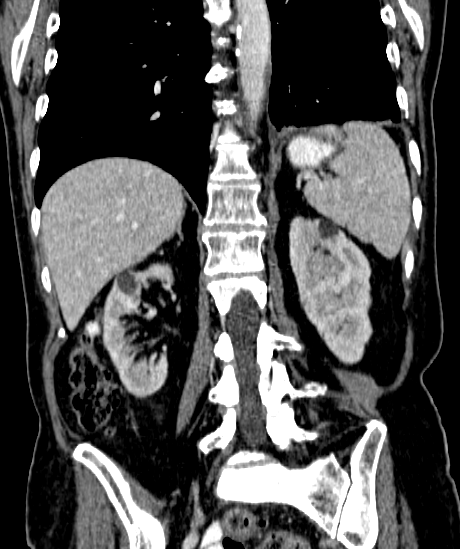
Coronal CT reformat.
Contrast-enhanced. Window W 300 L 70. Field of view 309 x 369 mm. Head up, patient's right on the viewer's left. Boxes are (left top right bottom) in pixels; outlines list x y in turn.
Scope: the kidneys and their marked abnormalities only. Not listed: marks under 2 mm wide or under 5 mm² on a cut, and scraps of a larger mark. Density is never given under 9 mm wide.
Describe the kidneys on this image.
Right kidney tissue: outline (153 266 166 266 171 272 173 281 162 281 160 279 148 279 147 283 141 287 141 301 135 307 133 313 127 316 124 326 128 340 136 355 135 360 137 362 139 362 143 359 156 359 158 357 167 355 167 371 161 388 150 395 136 395 126 388 118 370 112 361 112 358 105 342 105 325 103 313 106 299 110 293 109 291 114 286 115 282 118 283 123 292 128 295 132 295 137 287 137 283 135 281 135 278 131 274 134 270 139 272 145 272). Left kidney tissue: outline (295 217 303 217 305 219 310 219 312 221 314 221 316 217 319 217 319 231 323 239 331 239 341 230 345 236 364 253 370 264 370 320 373 332 365 348 361 361 357 362 352 366 348 366 344 362 341 362 330 351 323 340 325 334 323 333 320 335 313 325 313 323 307 319 304 310 305 303 300 301 295 276 292 272 291 263 289 261 289 226).
Focal abnormality of the right kidney, lateral part, 17 x 12 mm, at (115 271 138 296); mean about 15 HU, near water density. Focal abnormality of the left kidney, at (299 300 306 309); only its edge is cut here. 15 x 14 mm focal abnormality of the left kidney, upper pole, at (318 218 341 240); mean about -10 HU, lower than the kidney tissue beside it (about 105 HU).